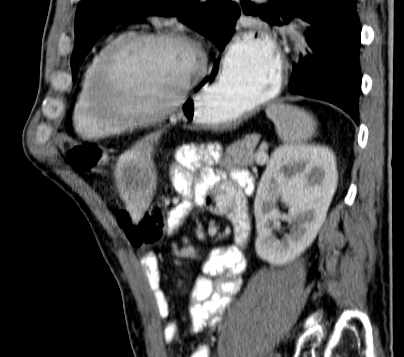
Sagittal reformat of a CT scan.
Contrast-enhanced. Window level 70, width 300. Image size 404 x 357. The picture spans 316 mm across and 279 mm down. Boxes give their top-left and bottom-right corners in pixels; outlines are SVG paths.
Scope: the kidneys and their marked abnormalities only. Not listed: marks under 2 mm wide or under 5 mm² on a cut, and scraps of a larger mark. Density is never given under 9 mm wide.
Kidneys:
Left kidney tissue: outline M292 145L322 146L331 150L335 155L338 172V184L335 195L328 209L326 220L318 232L317 236L304 253L288 263L270 264L258 257L255 248L257 230L254 215V198L260 179L265 171L268 161L273 152L277 148Z.
The left kidney shows no marked focal abnormality here.